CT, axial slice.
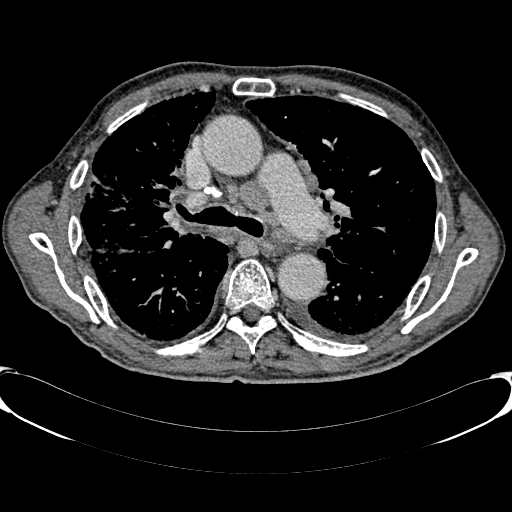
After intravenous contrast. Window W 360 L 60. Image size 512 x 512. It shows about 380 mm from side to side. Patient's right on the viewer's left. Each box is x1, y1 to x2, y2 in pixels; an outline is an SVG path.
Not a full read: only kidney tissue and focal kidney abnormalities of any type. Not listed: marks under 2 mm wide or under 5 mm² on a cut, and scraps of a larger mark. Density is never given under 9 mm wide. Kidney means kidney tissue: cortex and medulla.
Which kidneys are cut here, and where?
The slice lies above the level of the kidneys, by about 16 cm; no kidney tissue is cut.
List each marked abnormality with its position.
None.